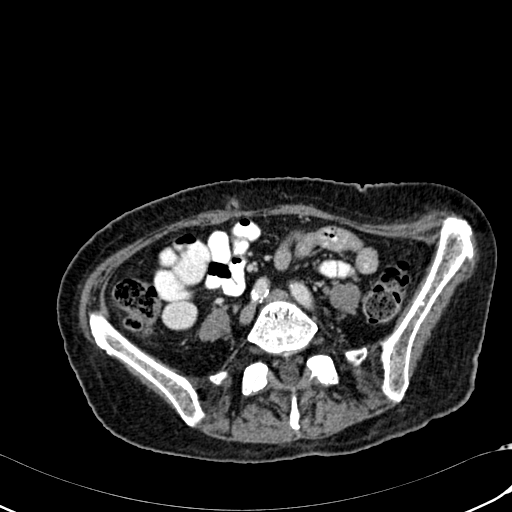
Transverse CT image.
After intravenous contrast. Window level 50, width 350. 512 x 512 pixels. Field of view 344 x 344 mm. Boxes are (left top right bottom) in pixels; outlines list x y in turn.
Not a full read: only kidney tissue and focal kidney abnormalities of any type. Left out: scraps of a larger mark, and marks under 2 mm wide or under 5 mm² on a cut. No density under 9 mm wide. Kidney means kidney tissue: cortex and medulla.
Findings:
The slice lies below the level of the kidneys, by about 4 cm; no kidney tissue is cut.